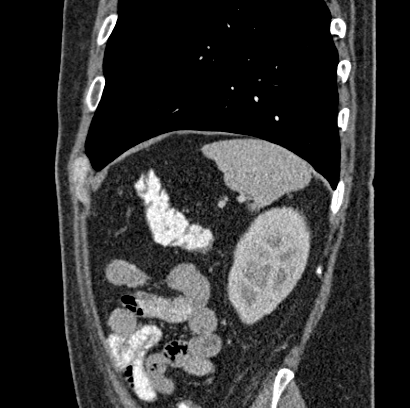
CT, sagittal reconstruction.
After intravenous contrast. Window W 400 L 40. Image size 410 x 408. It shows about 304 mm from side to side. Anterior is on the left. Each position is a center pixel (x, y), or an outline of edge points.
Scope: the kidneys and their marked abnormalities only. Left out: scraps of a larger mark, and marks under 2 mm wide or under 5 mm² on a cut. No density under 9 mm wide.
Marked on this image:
Left kidney tissue: outline (284, 207) (289, 207) (294, 210) (302, 212) (307, 218) (309, 229) (311, 231) (311, 248) (309, 250) (307, 265) (292, 292) (278, 305) (278, 307) (273, 312) (269, 315) (266, 315) (262, 319) (253, 324) (245, 324) (241, 321) (238, 314) (231, 305) (229, 294) (227, 292) (227, 284) (229, 282) (231, 266) (234, 261) (235, 249) (243, 234) (249, 229) (251, 224) (259, 215) (275, 208).
The left kidney shows no marked focal lesion here.